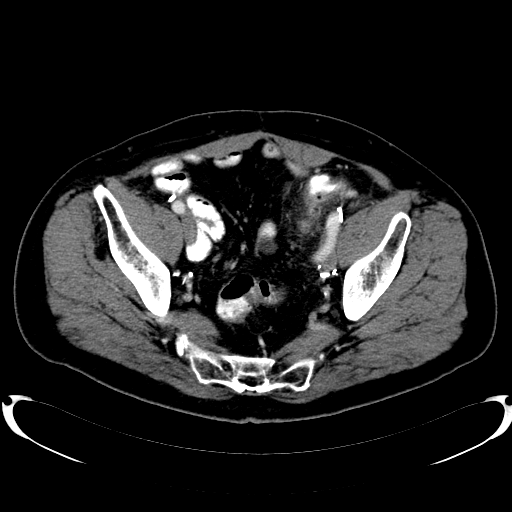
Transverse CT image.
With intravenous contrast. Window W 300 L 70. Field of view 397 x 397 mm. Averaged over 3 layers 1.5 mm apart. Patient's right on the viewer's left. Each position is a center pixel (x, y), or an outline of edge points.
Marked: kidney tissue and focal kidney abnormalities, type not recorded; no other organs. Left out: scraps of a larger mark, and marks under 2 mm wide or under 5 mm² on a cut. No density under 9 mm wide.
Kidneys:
The slice lies below the level of the kidneys, by roughly 11 cm; no kidney tissue is cut.